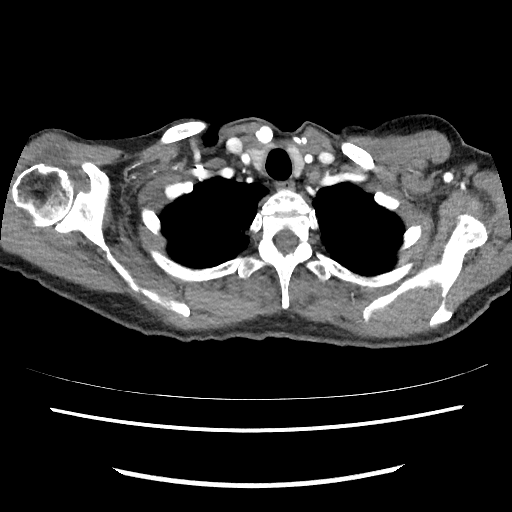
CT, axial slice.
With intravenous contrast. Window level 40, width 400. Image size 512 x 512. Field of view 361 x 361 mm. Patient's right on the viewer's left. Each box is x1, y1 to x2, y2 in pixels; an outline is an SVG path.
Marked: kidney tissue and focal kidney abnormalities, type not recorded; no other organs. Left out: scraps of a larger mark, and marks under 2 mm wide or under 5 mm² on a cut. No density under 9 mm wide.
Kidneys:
The slice lies above the level of the kidneys, by about 21 cm; no kidney tissue is cut.